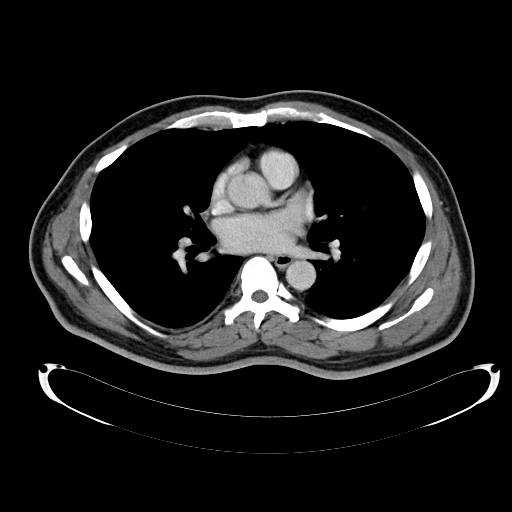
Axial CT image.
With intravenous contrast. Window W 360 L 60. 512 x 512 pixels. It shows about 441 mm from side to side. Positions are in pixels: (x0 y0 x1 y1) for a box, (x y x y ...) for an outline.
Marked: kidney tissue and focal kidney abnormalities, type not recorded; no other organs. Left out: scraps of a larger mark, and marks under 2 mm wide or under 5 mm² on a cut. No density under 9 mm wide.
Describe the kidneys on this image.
No kidney is on this slice, which lies roughly 12 cm above the level of the kidneys.